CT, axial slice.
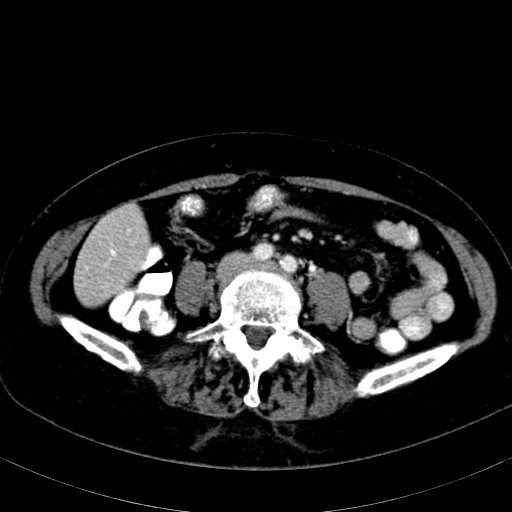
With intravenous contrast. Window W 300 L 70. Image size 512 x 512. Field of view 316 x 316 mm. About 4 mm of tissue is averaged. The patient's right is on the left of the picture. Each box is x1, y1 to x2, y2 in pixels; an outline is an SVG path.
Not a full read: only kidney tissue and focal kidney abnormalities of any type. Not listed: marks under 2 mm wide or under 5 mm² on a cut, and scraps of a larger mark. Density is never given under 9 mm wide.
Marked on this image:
The slice lies below the level of the kidneys, by about 4 cm; no kidney tissue is cut.